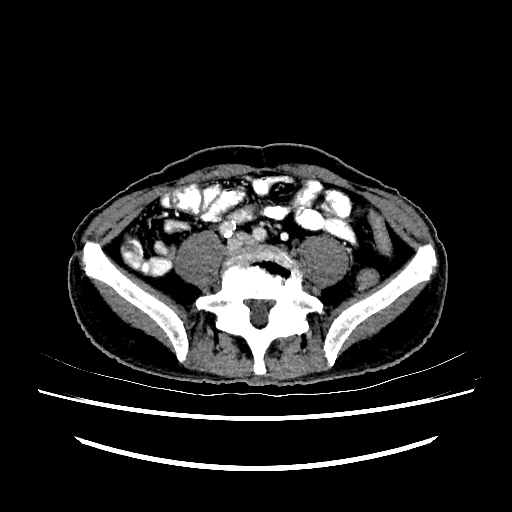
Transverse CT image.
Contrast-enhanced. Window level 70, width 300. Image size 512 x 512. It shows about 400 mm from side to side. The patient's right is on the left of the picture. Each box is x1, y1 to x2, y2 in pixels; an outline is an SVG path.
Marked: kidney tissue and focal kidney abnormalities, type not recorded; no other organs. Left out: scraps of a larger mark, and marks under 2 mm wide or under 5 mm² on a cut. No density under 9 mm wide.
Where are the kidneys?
No kidney is on this slice, which lies about 4 cm below the level of the kidneys.
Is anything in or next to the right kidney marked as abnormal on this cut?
No.
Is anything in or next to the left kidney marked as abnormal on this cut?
No.